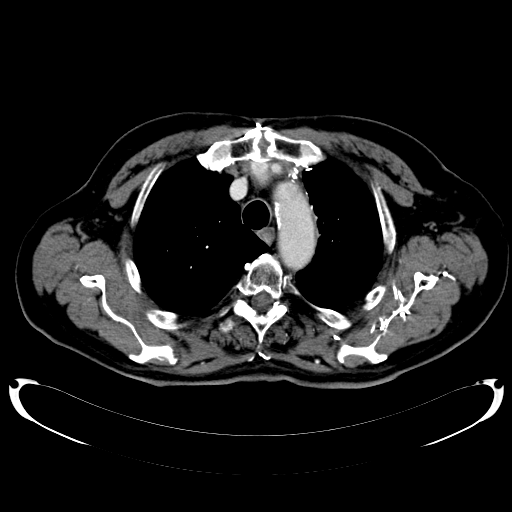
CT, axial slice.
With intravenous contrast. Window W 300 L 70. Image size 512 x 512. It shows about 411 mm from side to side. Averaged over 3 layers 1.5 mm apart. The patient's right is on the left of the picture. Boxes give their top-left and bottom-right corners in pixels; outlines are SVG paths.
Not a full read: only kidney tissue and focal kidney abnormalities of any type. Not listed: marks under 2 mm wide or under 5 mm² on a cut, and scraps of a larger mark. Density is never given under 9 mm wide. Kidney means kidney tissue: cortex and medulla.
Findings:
This slice is about 22 cm above the level of the kidneys and shows no kidney.